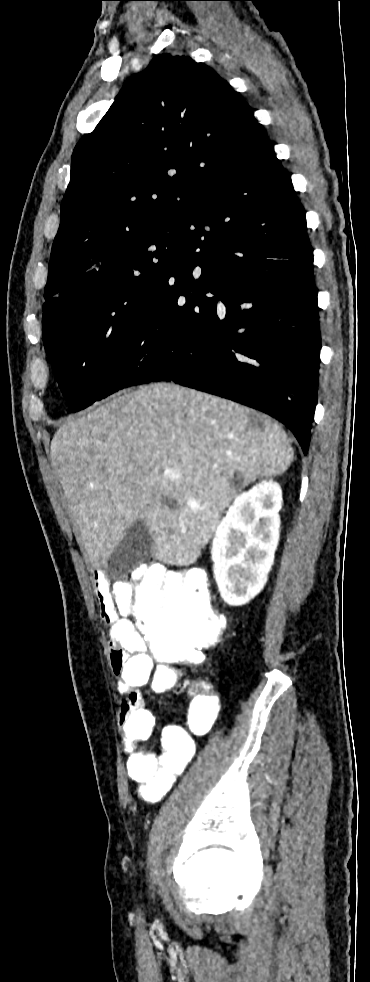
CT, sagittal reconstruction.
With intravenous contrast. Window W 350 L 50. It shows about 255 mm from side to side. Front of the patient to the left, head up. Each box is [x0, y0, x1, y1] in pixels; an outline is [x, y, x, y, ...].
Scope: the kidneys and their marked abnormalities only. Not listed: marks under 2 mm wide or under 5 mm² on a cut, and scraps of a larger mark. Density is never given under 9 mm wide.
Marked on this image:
Right kidney tissue: outline [261, 481, 276, 482, 281, 487, 283, 502, 280, 512, 281, 527, 279, 541, 276, 547, 273, 564, 265, 581, 264, 587, 247, 604, 241, 606, 231, 606, 228, 605, 220, 596, 218, 584, 213, 575, 213, 563, 210, 557, 213, 535, 215, 532, 216, 525, 225, 515, 226, 510, 232, 503, 232, 500, 235, 496].
The right kidney shows no marked focal lesion here.